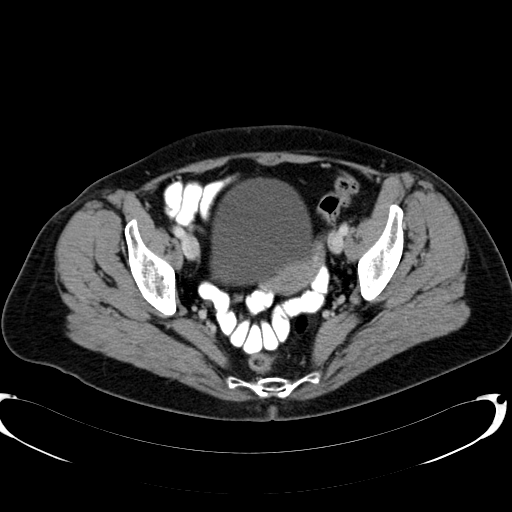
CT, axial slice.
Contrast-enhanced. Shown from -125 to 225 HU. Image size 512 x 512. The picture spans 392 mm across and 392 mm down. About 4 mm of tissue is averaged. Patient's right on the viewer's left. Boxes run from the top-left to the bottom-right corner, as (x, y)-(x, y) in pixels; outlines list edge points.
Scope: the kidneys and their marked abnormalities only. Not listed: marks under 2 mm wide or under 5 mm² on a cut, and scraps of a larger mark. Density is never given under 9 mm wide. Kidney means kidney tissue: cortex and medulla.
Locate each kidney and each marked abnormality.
The slice lies below the level of the kidneys, by about 12 cm; no kidney tissue is cut.